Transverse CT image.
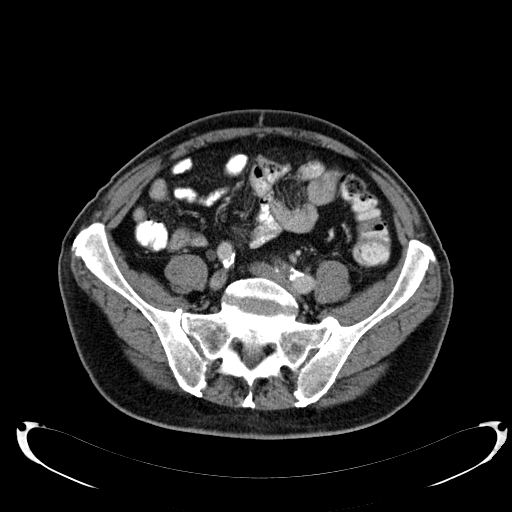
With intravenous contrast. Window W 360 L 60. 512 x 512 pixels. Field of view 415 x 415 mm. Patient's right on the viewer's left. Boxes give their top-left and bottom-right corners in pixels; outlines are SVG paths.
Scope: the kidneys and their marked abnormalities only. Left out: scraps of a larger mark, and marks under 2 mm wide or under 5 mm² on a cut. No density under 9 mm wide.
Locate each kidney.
No kidney is on this slice, which lies roughly 6 cm below the level of the kidneys.
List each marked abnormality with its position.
None.